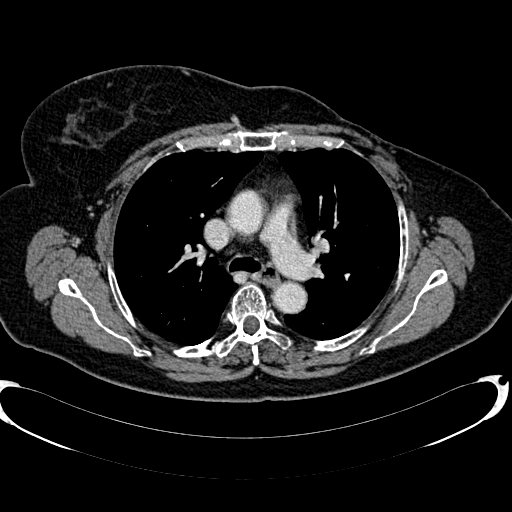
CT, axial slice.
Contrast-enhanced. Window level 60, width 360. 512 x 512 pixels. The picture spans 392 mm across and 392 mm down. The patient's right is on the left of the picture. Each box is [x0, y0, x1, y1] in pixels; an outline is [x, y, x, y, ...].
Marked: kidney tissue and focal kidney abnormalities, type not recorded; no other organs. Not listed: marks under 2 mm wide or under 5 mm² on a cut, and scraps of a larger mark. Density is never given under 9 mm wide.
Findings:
The slice lies above the level of the kidneys, by roughly 15 cm; no kidney tissue is cut.